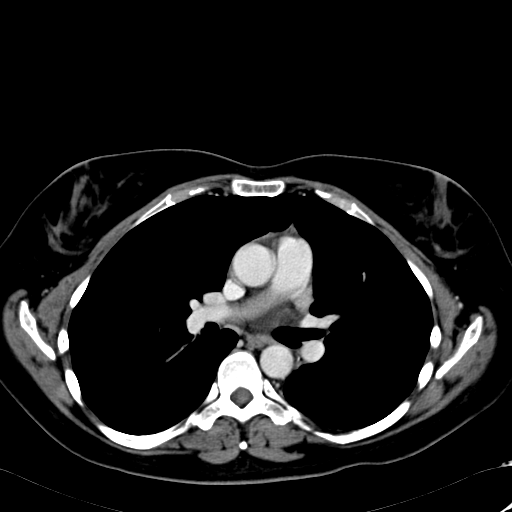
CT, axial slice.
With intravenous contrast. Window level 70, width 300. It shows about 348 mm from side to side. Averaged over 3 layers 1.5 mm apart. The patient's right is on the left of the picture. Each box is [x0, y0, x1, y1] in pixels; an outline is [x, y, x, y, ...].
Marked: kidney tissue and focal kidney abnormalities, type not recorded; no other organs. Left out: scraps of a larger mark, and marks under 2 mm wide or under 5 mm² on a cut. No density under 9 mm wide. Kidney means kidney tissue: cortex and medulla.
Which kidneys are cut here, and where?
This slice is roughly 13 cm above the level of the kidneys and shows no kidney.
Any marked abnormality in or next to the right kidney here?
No.
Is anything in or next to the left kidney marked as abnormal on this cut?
No.